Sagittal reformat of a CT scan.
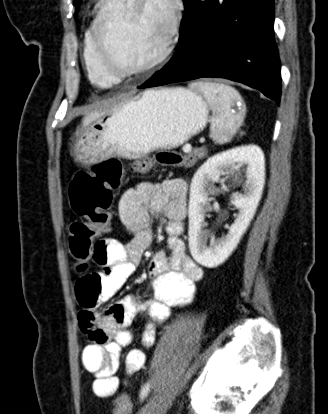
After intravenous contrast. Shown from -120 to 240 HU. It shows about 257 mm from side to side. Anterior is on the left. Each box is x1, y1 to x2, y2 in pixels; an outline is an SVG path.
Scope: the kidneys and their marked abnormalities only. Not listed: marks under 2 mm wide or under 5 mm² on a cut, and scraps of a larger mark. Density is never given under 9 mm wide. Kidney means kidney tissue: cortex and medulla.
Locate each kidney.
Left kidney x1=186 y1=143 x2=267 y2=269.
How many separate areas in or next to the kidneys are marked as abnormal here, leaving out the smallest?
None.
The left kidney shows no marked focal lesion here.